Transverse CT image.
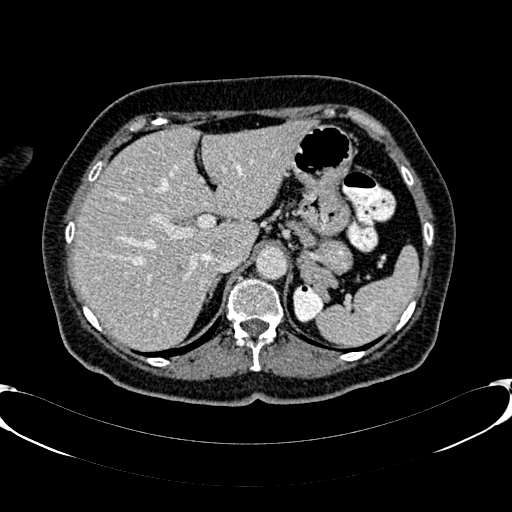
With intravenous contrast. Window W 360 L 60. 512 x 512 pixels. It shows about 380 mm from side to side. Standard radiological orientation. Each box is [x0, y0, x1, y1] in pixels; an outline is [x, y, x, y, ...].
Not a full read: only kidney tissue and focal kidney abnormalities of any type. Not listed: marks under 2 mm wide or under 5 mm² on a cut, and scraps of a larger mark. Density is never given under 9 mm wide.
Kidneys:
The slice lies above the level of the kidney, by less than 3 cm; no kidney tissue is cut.